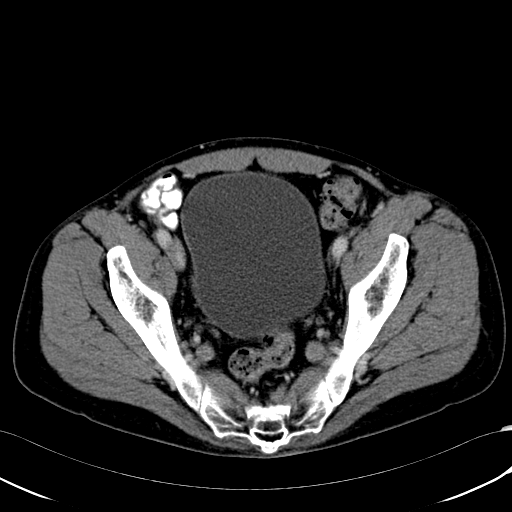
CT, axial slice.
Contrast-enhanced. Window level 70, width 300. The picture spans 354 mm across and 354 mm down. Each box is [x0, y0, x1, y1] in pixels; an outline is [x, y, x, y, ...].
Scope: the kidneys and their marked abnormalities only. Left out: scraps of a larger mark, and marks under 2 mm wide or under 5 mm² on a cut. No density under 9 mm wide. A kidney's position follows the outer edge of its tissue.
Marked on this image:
This slice is about 12 cm below the level of the kidneys and shows no kidney.